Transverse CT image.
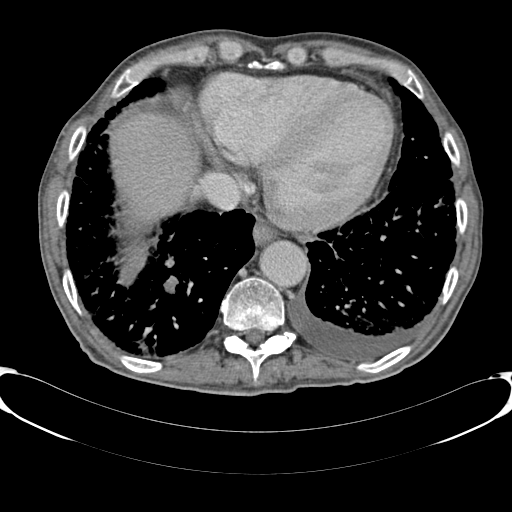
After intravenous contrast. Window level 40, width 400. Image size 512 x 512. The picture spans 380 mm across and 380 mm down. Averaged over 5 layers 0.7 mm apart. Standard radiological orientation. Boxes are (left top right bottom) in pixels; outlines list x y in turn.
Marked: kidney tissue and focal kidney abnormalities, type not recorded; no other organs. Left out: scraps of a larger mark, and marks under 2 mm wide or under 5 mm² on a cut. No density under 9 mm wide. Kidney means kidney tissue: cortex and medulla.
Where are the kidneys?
No kidney is on this slice, which lies roughly 4 cm above the level of the kidneys.
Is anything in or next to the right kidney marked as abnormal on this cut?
No.
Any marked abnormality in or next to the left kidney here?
No.